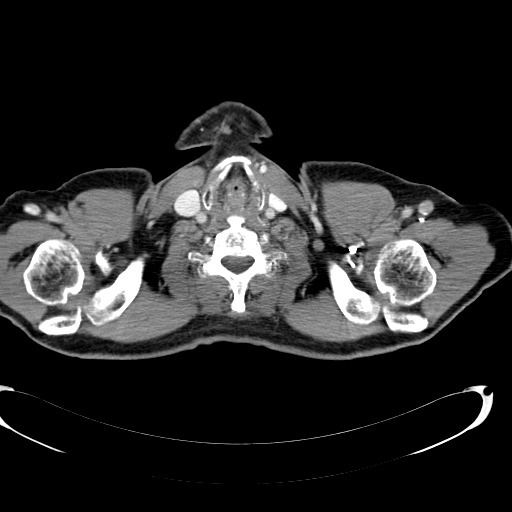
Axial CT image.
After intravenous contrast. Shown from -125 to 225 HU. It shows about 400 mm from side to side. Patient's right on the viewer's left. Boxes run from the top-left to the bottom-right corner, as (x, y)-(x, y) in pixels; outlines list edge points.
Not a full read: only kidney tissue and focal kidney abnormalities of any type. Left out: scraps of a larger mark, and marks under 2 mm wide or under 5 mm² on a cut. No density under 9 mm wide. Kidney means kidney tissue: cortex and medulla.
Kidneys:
The slice lies above the level of the kidney, by roughly 32 cm; no kidney tissue is cut.